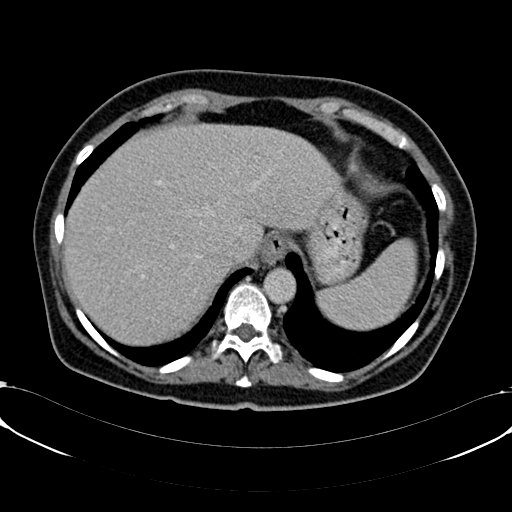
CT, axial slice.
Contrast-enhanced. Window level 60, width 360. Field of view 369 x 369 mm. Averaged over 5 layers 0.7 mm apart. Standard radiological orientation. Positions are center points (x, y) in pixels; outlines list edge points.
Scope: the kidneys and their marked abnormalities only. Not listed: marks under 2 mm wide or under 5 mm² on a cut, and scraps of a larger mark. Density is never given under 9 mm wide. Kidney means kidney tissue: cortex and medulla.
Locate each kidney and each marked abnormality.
The slice lies above the level of the kidneys, by about 4 cm; no kidney tissue is cut.